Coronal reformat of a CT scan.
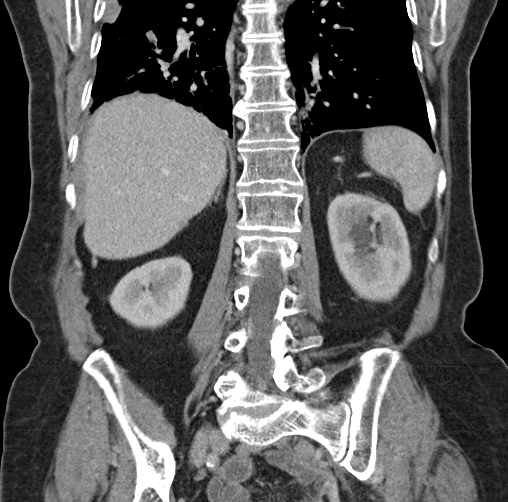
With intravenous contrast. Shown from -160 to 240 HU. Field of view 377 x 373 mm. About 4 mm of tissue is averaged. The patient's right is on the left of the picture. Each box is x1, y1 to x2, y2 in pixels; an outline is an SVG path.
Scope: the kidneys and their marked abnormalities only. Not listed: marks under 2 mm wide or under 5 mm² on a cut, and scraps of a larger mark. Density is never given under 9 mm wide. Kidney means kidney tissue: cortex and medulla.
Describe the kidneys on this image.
The right renal parenchyma is at x1=108 y1=254 x2=194 y2=330. Left kidney x1=324 y1=191 x2=414 y2=302.
No focal lesion is recorded in either kidney on this cut.